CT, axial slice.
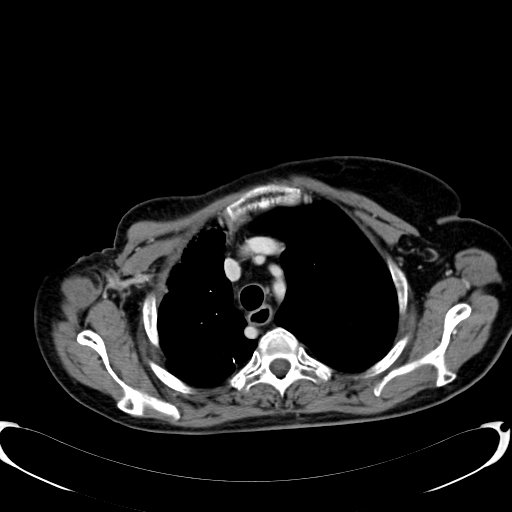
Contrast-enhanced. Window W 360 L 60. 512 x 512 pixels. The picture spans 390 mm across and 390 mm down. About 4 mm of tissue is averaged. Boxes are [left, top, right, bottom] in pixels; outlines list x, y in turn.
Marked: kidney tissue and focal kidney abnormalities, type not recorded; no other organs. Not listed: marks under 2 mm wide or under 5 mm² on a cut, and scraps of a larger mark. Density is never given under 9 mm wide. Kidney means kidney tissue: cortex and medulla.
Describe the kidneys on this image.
This slice is roughly 23 cm above the level of the kidney and shows no kidney.